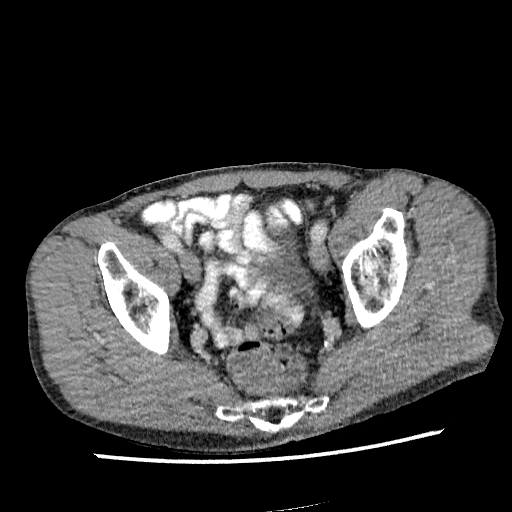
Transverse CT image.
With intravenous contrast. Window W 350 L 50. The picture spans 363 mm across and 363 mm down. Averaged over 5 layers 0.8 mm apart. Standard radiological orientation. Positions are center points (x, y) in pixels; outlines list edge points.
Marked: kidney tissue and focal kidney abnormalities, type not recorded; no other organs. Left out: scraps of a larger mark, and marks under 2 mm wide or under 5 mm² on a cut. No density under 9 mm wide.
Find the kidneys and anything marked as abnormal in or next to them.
This slice is roughly 11 cm below the level of the kidneys and shows no kidney.